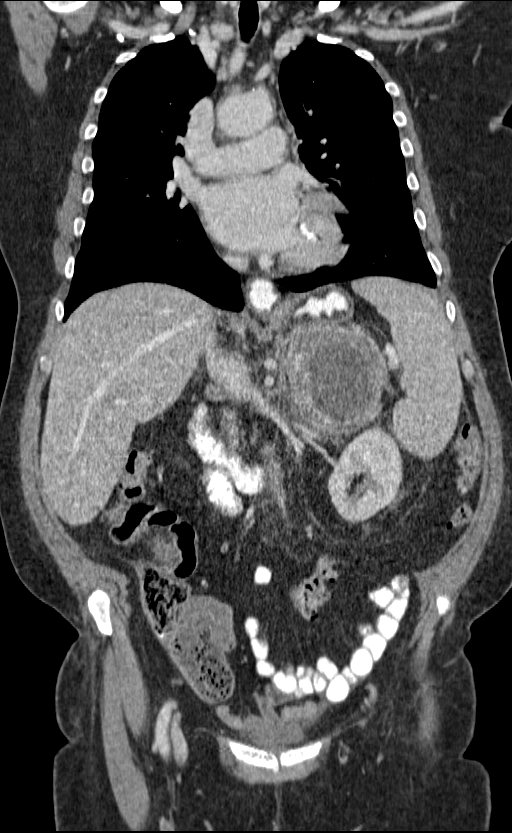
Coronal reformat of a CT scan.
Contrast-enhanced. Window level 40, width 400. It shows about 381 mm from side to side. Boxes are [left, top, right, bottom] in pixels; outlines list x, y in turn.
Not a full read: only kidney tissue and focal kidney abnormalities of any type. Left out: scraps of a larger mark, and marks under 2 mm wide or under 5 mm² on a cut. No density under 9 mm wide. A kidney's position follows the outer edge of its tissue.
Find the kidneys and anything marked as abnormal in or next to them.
No right kidney on this image. Left kidney tissue: outline [364, 431, 381, 431, 395, 443, 398, 448, 400, 456, 402, 479, 400, 481, 399, 488, 395, 498, 385, 508, 378, 512, 370, 520, 366, 520, 361, 524, 349, 524, 337, 512, 335, 505, 332, 502, 331, 495, 329, 493, 328, 482, 345, 448, 358, 435, 360, 435].
87 mm mass next to the left kidney, outline [308, 325, 340, 325, 355, 331, 359, 331, 365, 335, 368, 335, 375, 339, 382, 361, 380, 393, 372, 410, 372, 417, 367, 423, 358, 427, 353, 433, 349, 433, 342, 437, 330, 437, 328, 435, 319, 433, 321, 421, 300, 411, 295, 392, 288, 379, 288, 375, 290, 373, 287, 369, 287, 365, 289, 363, 287, 339, 295, 331, 301, 327, 305, 327]; more likely adrenal than renal; about 35 HU inside, lower than the kidney tissue beside it (about 120 HU).